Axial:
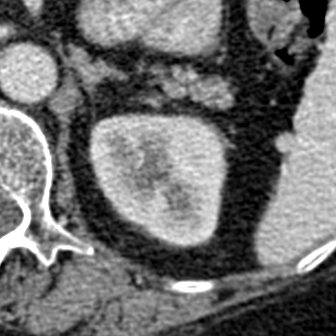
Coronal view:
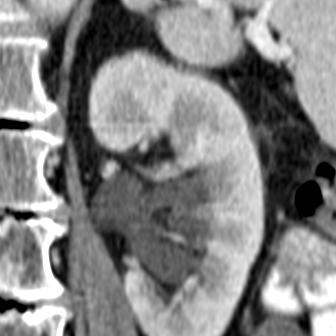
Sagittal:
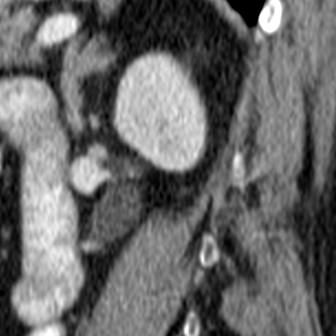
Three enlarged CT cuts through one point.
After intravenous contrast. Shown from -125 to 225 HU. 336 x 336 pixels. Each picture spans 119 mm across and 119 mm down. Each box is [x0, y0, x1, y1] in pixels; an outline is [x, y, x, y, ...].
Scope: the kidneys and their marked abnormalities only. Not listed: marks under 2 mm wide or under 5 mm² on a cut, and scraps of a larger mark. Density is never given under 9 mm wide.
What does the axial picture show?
Left kidney tissue: [88, 113, 226, 249]; the slice crosses its upper pole.
No focal lesion is recorded in the left kidney on this cut.
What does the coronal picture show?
The left renal parenchyma is at [86, 51, 267, 335].
The left kidney shows no marked focal lesion here.
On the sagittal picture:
Left kidney [111, 49, 209, 176].
The left kidney shows no marked focal lesion here.